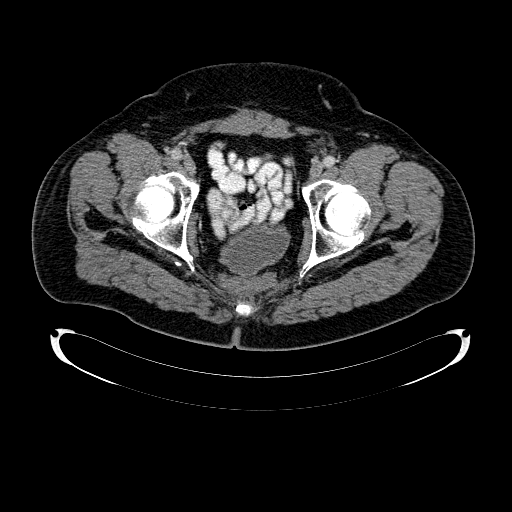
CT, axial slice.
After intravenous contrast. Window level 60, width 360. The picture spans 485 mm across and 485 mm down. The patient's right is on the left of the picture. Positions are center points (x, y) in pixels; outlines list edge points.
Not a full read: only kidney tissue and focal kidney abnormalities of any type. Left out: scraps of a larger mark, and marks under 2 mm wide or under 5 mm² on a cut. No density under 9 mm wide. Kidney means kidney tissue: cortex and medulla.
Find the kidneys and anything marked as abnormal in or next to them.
No kidney is on this slice, which lies about 15 cm below the level of the kidneys.